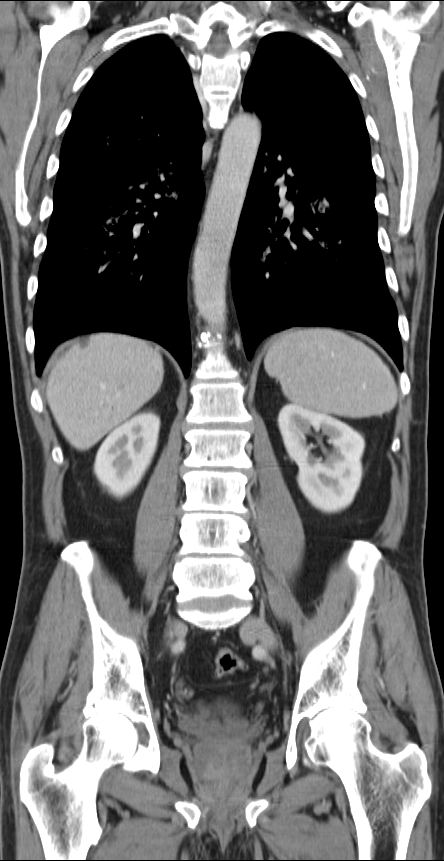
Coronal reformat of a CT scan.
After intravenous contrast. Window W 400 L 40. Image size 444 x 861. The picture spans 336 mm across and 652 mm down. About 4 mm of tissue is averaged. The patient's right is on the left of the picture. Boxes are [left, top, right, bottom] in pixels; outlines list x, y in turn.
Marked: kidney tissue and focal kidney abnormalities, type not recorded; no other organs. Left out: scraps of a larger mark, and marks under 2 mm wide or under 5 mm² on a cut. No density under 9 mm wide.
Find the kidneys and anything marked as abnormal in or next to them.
Right kidney tissue: [92, 411, 161, 499]. Left kidney [276, 402, 367, 514].
No lesion is recorded in either kidney on this cut.